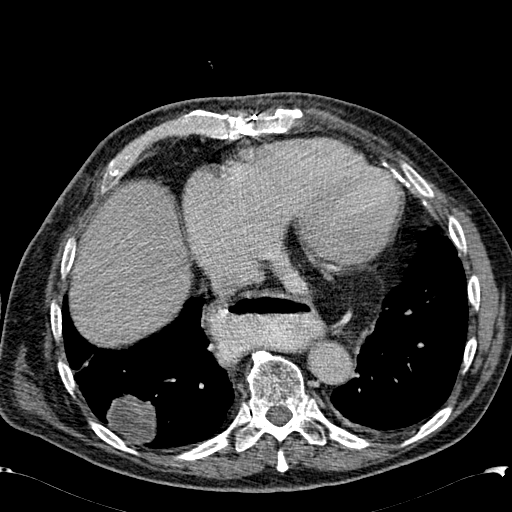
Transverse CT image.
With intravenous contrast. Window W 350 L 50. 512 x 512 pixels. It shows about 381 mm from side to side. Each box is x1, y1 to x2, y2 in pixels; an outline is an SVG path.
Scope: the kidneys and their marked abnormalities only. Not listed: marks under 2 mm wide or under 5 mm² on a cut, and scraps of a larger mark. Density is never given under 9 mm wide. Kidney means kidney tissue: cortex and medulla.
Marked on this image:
The slice lies above the level of the kidneys, by about 6 cm; no kidney tissue is cut.